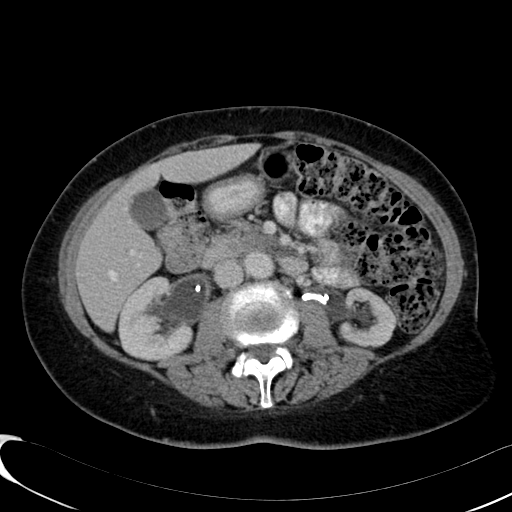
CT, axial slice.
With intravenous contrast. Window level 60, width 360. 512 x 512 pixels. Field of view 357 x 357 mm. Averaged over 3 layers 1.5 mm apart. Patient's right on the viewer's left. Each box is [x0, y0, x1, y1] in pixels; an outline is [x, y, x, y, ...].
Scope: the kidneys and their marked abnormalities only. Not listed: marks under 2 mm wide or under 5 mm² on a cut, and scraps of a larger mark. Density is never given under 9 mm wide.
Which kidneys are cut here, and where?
Right kidney tissue: outline [155, 277, 163, 277, 168, 279, 169, 283, 169, 294, 168, 292, 167, 295, 165, 292, 158, 300, 154, 300, 148, 309, 149, 315, 156, 318, 156, 325, 158, 326, 156, 329, 156, 332, 159, 334, 166, 334, 176, 330, 180, 326, 186, 326, 191, 328, 191, 340, 189, 341, 188, 346, 184, 350, 180, 351, 174, 356, 170, 356, 166, 359, 159, 360, 145, 360, 132, 356, 122, 346, 119, 334, 120, 317, 123, 305, 128, 300, 128, 298, 143, 283], cut through its interpolar region. Left kidney tissue: outline [354, 288, 366, 288, 372, 293, 379, 295, 381, 299, 392, 308, 392, 312, 397, 318, 395, 331, 393, 331, 392, 337, 383, 346, 361, 347, 351, 343, 350, 341, 347, 341, 345, 338, 341, 336, 340, 328, 341, 324, 344, 321, 349, 321, 352, 326, 362, 330, 363, 328, 368, 328, 371, 324, 374, 323, 374, 320, 376, 319, 373, 310, 365, 302, 355, 302, 350, 308, 347, 308, 344, 305, 344, 300, 346, 299, 347, 294].
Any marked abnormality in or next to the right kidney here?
No. No focal abnormality is marked in the right kidney on this image.
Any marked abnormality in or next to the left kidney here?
No. No focal abnormality is recorded in the left kidney on this cut.